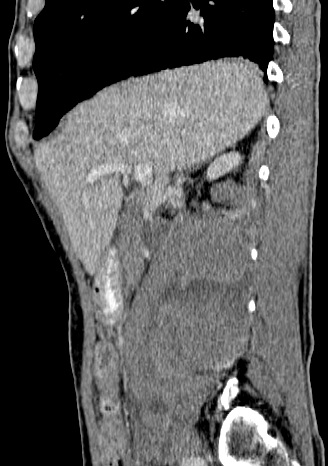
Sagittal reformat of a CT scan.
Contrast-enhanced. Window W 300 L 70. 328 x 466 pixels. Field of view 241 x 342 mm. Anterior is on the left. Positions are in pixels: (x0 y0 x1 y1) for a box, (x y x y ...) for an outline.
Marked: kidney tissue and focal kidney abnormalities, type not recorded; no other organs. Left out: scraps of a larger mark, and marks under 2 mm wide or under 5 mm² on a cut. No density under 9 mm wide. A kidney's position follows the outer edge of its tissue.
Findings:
Right kidney tissue: (204 149 243 184).
No abnormality is recorded in the right kidney on this cut.